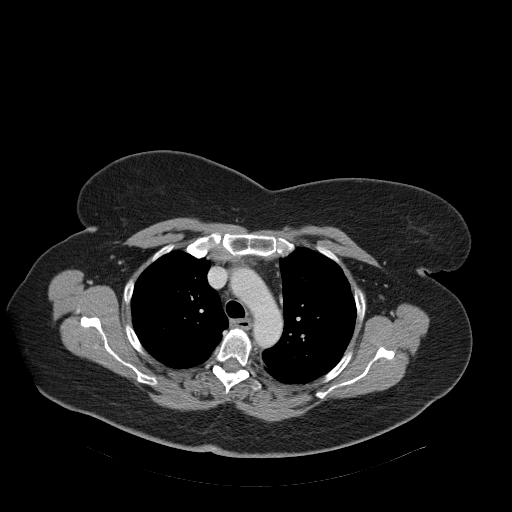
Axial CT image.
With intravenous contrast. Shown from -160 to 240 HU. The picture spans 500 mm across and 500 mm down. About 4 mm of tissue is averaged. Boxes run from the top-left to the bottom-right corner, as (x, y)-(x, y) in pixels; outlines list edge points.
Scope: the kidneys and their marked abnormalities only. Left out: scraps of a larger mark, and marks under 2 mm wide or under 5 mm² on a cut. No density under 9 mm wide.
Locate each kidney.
No kidney is on this slice, which lies about 19 cm above the level of the kidneys.
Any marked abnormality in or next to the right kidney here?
No.
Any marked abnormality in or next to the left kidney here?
No.